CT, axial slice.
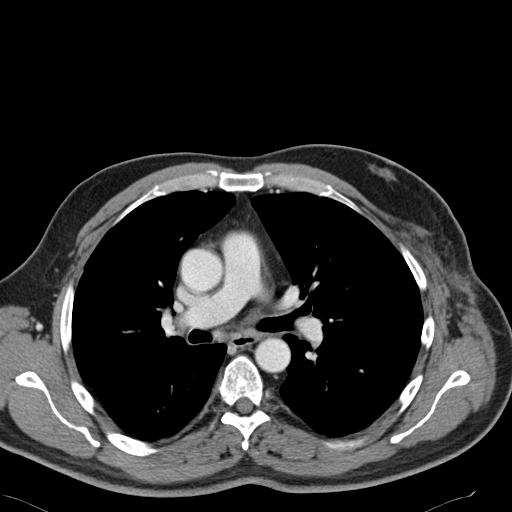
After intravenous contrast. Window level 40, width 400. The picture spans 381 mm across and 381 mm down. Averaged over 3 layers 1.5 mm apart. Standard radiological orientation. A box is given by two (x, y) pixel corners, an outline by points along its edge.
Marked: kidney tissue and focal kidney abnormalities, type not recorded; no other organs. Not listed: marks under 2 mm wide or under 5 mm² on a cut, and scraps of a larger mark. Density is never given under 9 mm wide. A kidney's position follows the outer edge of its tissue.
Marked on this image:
This slice is about 15 cm above the level of the kidneys and shows no kidney.